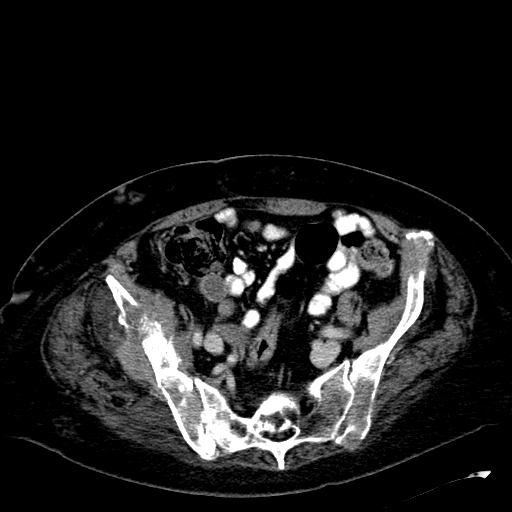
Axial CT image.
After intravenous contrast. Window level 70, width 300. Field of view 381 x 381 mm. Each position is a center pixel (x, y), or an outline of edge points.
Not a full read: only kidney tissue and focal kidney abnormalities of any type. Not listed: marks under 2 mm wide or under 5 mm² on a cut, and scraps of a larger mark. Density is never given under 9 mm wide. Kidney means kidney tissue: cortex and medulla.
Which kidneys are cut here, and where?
No kidney is on this slice, which lies roughly 7 cm below the level of the kidneys.
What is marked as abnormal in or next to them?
None.